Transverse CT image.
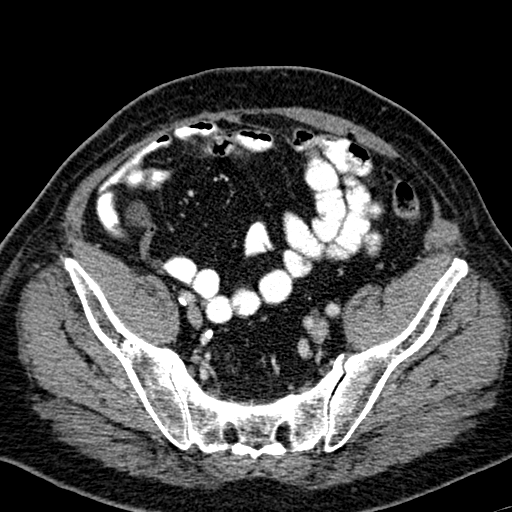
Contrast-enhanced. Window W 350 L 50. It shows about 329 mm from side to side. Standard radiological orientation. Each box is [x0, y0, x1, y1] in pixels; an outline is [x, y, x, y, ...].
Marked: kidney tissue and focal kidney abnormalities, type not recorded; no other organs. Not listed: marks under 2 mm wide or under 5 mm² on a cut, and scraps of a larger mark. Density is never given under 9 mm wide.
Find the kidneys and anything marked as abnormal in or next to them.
This slice is roughly 9 cm below the level of the kidneys and shows no kidney.